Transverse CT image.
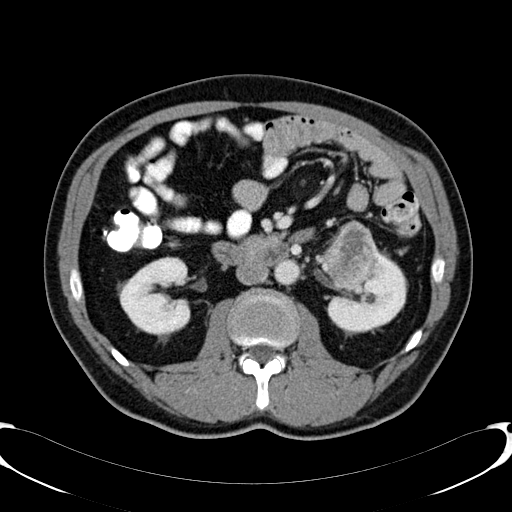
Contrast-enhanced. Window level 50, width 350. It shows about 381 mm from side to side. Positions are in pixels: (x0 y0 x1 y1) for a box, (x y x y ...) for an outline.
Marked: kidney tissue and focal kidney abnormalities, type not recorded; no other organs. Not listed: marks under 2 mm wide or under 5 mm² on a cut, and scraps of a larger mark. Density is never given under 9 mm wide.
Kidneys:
Right kidney (118 256 192 337), at the level of its interpolar region. Left kidney tissue: outline (376 251 382 255 390 258 401 269 401 272 404 273 407 282 407 298 404 306 389 322 369 331 352 331 339 327 330 319 328 314 328 305 334 299 350 303 364 302 369 304 371 302 371 297 373 295 362 286 374 270 376 263), cut through its interpolar region.
The left kidney has a lesion of 54 mm, anteromedial part, outline (349 222 357 222 366 226 371 232 376 247 376 264 374 271 363 284 362 291 359 294 355 294 353 291 348 289 338 287 329 277 325 261 327 248 331 244 333 237 340 230 342 225); attenuation near 80 HU, lower than the kidney tissue beside it (about 145 HU).
The right kidney shows no marked lesion here.